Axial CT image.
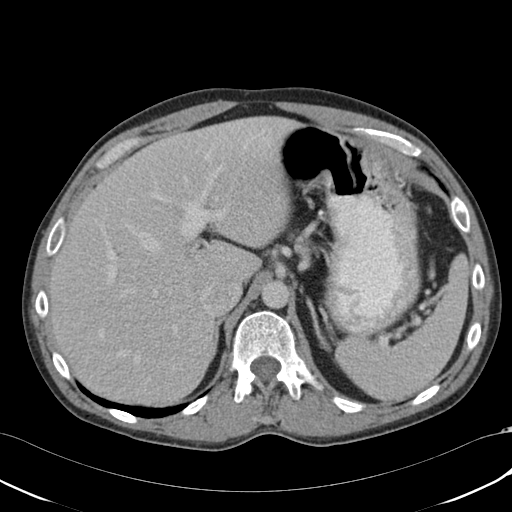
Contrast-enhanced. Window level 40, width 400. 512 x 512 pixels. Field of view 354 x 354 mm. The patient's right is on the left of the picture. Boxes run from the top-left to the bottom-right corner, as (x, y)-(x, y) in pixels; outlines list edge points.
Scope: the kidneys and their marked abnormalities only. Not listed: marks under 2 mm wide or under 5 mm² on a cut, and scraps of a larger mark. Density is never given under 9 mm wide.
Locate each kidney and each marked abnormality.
No kidney is on this slice, which lies less than 3 cm above the level of the kidneys.